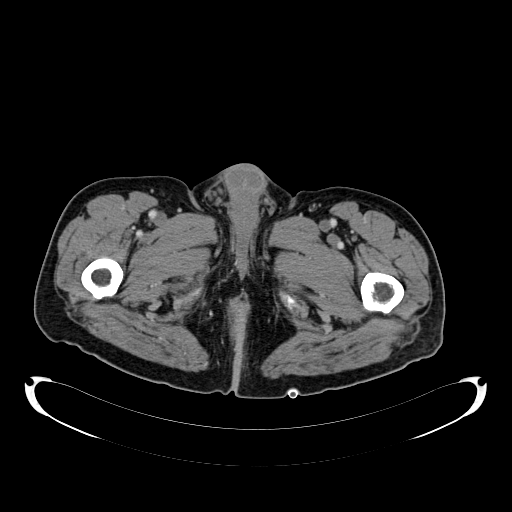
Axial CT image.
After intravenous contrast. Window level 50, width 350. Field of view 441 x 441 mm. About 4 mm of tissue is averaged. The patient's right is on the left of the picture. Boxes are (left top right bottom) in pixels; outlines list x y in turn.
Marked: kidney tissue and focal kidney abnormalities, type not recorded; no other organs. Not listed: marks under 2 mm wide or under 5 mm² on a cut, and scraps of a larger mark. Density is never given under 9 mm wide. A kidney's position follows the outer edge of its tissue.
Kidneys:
This slice is roughly 19 cm below the level of the kidneys and shows no kidney.